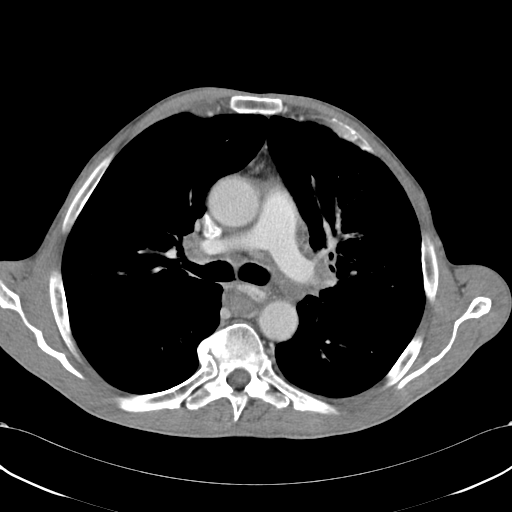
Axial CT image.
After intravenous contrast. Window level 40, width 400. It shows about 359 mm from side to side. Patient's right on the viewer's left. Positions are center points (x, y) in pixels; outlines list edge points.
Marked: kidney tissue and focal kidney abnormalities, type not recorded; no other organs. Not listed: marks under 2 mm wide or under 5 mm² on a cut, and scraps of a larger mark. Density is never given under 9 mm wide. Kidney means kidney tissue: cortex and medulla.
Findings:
No kidney is on this slice, which lies about 20 cm above the level of the kidney.